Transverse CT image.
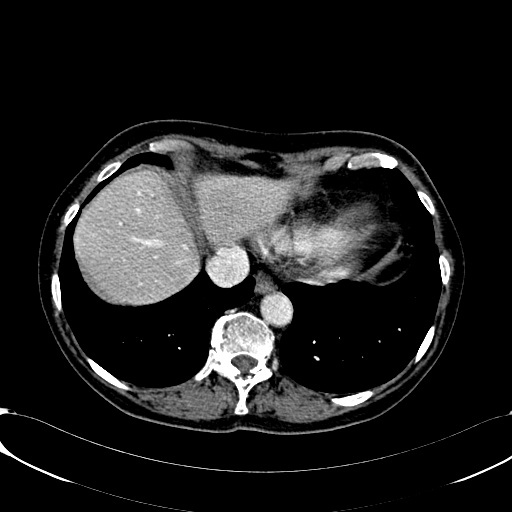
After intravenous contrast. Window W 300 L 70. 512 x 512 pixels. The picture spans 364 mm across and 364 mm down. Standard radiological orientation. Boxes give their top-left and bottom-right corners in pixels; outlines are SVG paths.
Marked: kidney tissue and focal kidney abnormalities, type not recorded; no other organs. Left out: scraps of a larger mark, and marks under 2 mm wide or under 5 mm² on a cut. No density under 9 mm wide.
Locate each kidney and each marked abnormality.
This slice is about 6 cm above the level of the kidneys and shows no kidney.